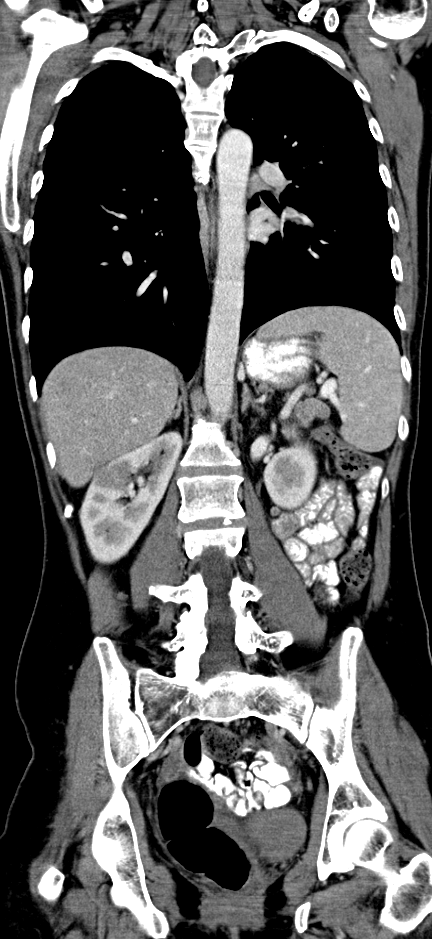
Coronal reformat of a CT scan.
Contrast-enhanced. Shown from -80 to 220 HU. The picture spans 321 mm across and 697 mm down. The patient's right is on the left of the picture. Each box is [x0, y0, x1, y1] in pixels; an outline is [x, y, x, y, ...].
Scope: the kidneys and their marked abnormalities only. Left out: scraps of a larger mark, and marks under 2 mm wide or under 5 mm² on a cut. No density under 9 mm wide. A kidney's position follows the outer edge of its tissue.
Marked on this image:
Right kidney tissue: outline [168, 432, 175, 432, 179, 434, 182, 441, 181, 450, 164, 495, 153, 512, 151, 519, 135, 544, 123, 557, 112, 563, 104, 563, 98, 561, 91, 554, 88, 547, 80, 515, 83, 501, 85, 499, 86, 493, 89, 489, 91, 482, 97, 473, 98, 484, 104, 487, 108, 487, 121, 480, 125, 477, 125, 472, 128, 465, 127, 462, 117, 462, 105, 470, 101, 469, 116, 457, 142, 446, 156, 437]. Left kidney tissue: in two parts, outline [296, 443, 301, 443, 307, 446, 315, 457, 315, 482, 310, 494, 302, 504, 292, 509, 285, 509, 277, 506, 273, 502, 264, 481, 264, 471, 268, 461, 274, 455, 280, 450, 294, 445] and [282, 425, 298, 440].
27 mm abnormality of the right kidney, lateral part, at [96, 460, 129, 488]; average density 80 HU, lower than the kidney tissue beside it (about 125 HU).
No focal abnormality is marked in the left kidney on this image.